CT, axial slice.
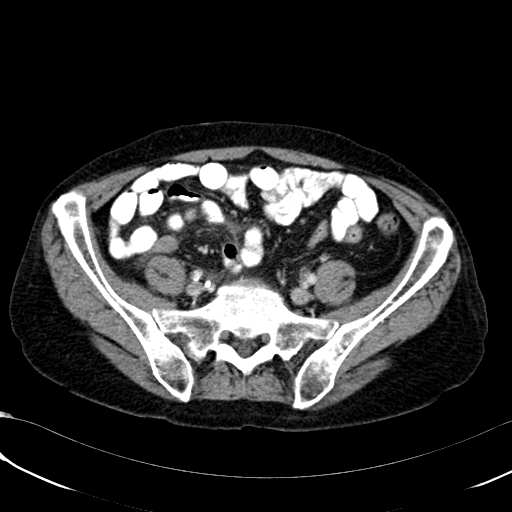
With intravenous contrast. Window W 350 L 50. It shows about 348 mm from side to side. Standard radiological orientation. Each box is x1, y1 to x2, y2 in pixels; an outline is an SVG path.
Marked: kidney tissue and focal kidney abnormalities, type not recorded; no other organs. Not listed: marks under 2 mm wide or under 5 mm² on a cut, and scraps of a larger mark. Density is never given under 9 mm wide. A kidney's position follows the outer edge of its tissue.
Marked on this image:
This slice is about 6 cm below the level of the kidneys and shows no kidney.